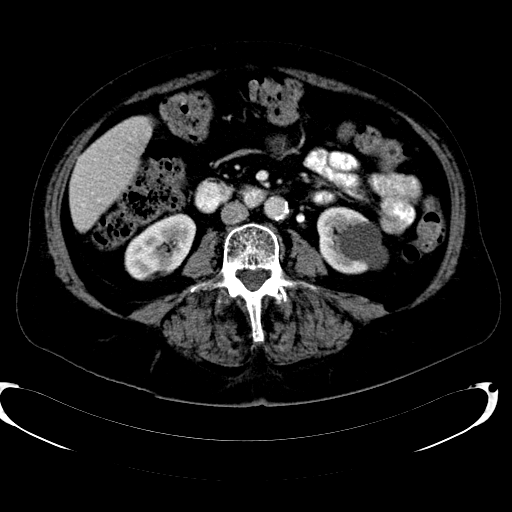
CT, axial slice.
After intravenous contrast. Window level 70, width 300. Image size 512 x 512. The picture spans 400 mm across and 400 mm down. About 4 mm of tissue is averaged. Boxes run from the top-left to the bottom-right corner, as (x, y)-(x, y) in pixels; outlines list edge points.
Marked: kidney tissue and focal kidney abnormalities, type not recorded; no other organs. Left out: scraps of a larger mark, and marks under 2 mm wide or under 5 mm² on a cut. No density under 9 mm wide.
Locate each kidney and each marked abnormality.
The right renal parenchyma is at (123, 212)-(198, 282). Left kidney tissue: outline (333, 207) (346, 207) (347, 209) (358, 212) (367, 220) (363, 222) (358, 222) (341, 233) (338, 239) (338, 249) (346, 259) (350, 261) (364, 262) (368, 267) (371, 267) (372, 270) (368, 270) (362, 273) (344, 273) (334, 269) (324, 260) (320, 251) (320, 237) (317, 230) (317, 221) (324, 211) (331, 209); the slice crosses its lower third.
Abnormality of the right kidney, at (154, 274)-(163, 280); seen only at its margin on this cut. Abnormality of the left kidney, lateral part, 43 mm, outline (363, 221) (374, 222) (378, 225) (381, 235) (381, 244) (389, 255) (389, 261) (383, 268) (379, 270) (367, 267) (363, 262) (349, 261) (345, 259) (338, 250) (338, 238) (341, 232) (349, 226) (357, 222); attenuation near 10 HU, near water density, lower than the kidney tissue beside it (about 100 HU).
Summary: two marked abnormalities.